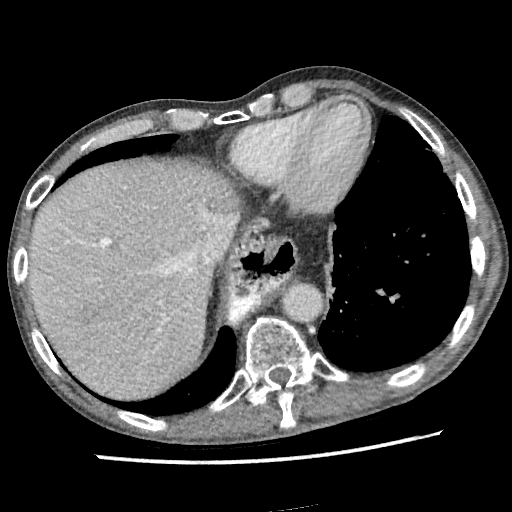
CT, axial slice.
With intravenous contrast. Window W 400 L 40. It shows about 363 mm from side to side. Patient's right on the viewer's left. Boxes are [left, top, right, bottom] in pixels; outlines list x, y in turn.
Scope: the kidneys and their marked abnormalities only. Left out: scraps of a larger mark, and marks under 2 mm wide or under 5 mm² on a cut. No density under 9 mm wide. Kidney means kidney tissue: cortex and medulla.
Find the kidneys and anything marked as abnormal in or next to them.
The slice lies above the level of the kidneys, by less than 3 cm; no kidney tissue is cut.